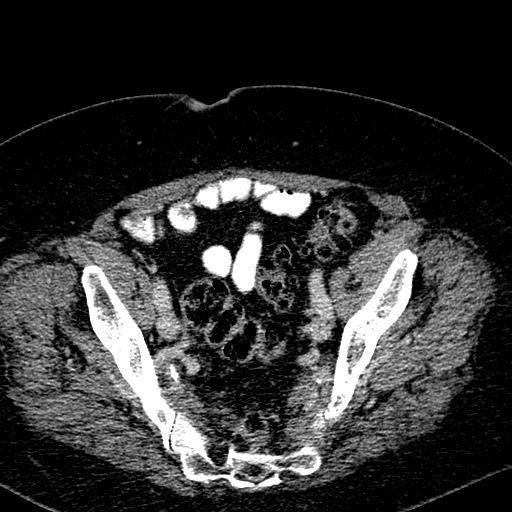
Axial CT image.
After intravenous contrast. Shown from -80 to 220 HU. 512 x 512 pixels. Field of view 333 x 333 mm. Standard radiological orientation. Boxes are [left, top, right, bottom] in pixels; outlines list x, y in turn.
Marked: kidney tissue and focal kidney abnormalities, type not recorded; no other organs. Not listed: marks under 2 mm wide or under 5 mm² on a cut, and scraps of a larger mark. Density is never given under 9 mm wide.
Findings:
No kidney is on this slice, which lies roughly 11 cm below the level of the kidneys.